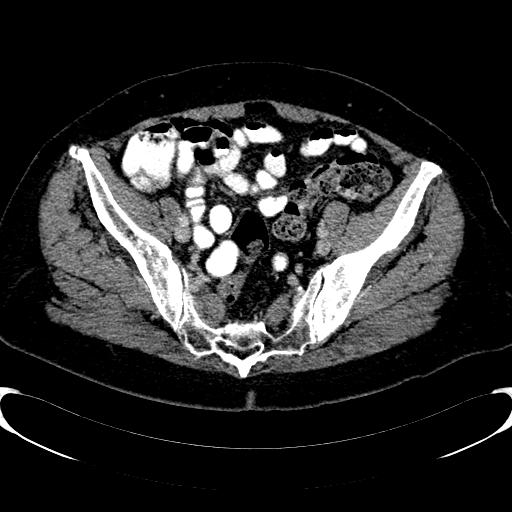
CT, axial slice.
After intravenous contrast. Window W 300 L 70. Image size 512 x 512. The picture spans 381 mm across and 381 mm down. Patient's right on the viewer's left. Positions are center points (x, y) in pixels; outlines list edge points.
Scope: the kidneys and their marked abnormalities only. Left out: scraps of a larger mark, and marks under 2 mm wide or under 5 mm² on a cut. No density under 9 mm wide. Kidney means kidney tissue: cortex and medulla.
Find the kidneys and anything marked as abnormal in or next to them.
The slice lies below the level of the kidneys, by about 7 cm; no kidney tissue is cut.